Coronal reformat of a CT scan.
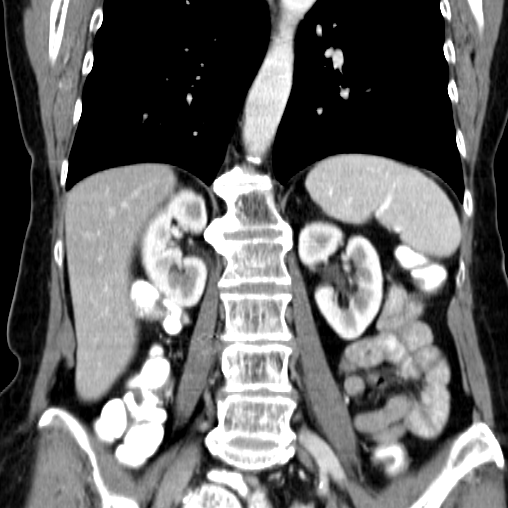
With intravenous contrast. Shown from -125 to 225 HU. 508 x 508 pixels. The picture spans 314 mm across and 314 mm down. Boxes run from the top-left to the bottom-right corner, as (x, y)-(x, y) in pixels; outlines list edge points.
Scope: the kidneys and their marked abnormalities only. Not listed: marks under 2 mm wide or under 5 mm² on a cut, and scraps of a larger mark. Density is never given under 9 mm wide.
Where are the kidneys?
Right kidney tissue: (141, 189)-(209, 308). Left kidney tissue: in two parts, outline (312, 223) (327, 223) (335, 226) (341, 232) (343, 240) (341, 245) (338, 247) (335, 253) (329, 258) (326, 263) (322, 263) (316, 266) (308, 266) (303, 263) (299, 255) (299, 240) (303, 229) and outline (358, 236) (368, 241) (377, 253) (382, 271) (382, 300) (376, 315) (362, 335) (355, 340) (345, 340) (334, 330) (323, 315) (315, 298) (315, 291) (317, 287) (321, 284) (328, 283) (335, 288) (338, 303) (344, 308) (346, 308) (349, 305) (351, 297) (356, 290) (356, 268) (350, 261) (346, 259) (346, 249) (348, 242) (352, 238).
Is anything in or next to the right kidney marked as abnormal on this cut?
No. The right kidney shows no marked focal lesion here.
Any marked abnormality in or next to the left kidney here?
No. No focal abnormality is marked in the left kidney on this image.